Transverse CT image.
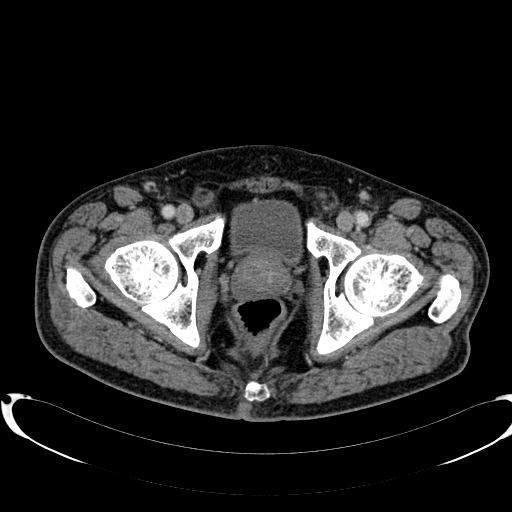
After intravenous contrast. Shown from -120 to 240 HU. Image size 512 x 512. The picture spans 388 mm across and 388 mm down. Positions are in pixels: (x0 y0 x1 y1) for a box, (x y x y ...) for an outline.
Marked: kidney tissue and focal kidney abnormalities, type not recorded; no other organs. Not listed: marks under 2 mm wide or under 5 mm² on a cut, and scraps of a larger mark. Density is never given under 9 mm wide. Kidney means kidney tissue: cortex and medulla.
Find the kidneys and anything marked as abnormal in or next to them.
No kidney is on this slice, which lies roughly 16 cm below the level of the kidneys.